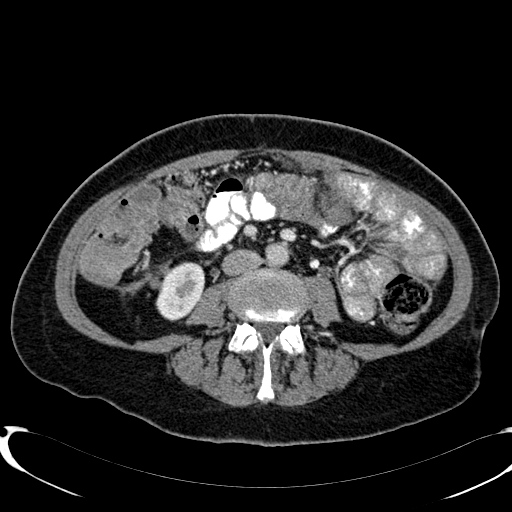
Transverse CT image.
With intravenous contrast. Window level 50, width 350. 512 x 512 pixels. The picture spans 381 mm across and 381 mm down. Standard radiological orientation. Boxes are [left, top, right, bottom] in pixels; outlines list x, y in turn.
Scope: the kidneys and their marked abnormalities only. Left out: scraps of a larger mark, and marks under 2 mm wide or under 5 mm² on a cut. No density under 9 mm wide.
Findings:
Right kidney [155, 260, 206, 322], cut through its lower pole. The left kidney is not seen on this cut.
No abnormality is recorded in the right kidney on this cut.